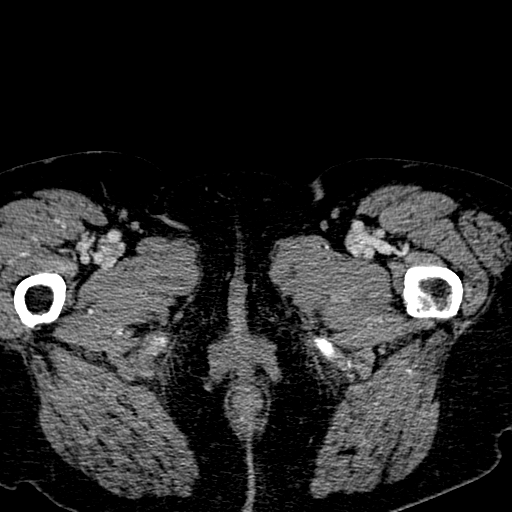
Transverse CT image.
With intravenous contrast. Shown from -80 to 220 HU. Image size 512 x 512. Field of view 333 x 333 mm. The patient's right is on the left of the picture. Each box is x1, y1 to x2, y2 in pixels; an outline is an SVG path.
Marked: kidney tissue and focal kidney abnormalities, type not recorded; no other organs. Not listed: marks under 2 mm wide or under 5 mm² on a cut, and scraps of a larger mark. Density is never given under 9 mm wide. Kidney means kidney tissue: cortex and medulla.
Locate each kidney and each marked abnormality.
No kidney is on this slice, which lies about 22 cm below the level of the kidneys.